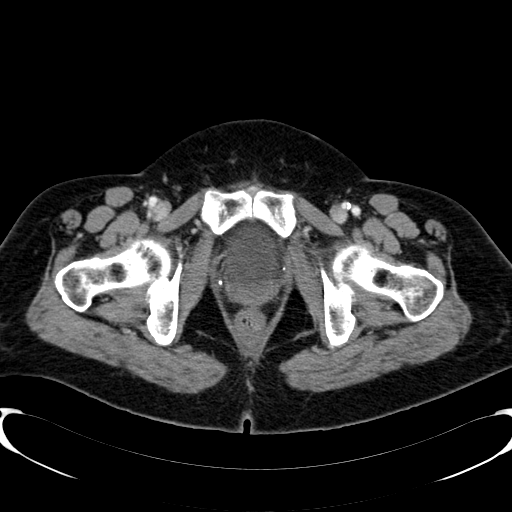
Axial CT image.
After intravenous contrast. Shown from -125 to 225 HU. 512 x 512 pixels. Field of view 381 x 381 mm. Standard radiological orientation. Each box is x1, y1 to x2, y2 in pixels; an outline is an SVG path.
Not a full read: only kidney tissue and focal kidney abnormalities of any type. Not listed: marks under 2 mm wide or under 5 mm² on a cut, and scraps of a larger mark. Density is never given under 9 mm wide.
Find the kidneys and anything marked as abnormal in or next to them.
No kidney is on this slice, which lies roughly 18 cm below the level of the kidneys.